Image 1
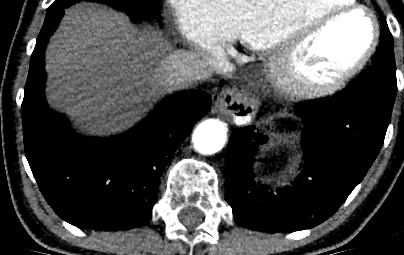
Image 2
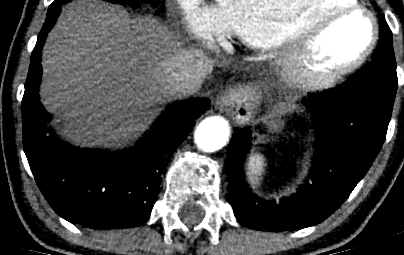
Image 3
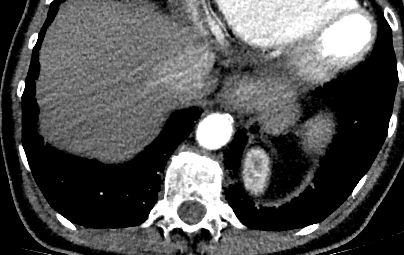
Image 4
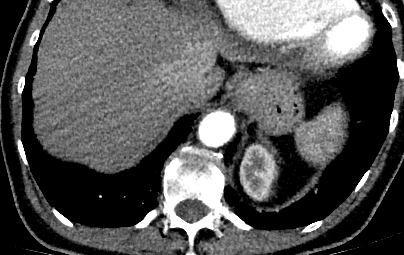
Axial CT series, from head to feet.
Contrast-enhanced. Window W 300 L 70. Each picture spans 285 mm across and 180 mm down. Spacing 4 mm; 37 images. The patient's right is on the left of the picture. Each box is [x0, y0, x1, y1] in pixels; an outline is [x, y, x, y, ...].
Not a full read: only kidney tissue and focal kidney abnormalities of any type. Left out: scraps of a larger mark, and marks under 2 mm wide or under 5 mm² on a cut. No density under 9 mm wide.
The left kidney comes into view on image 2. Image 2: left kidney [247, 153, 266, 180]. Images 1 to 4: no lesion recorded.
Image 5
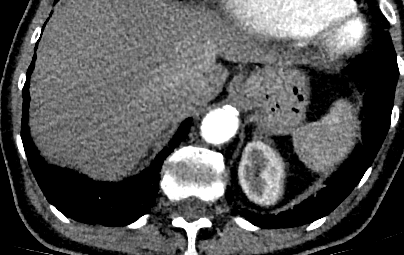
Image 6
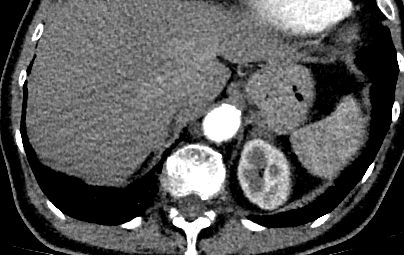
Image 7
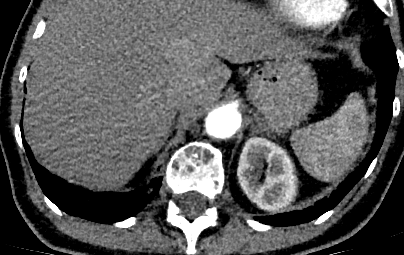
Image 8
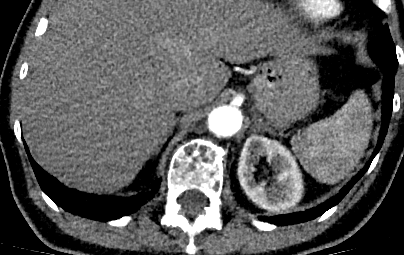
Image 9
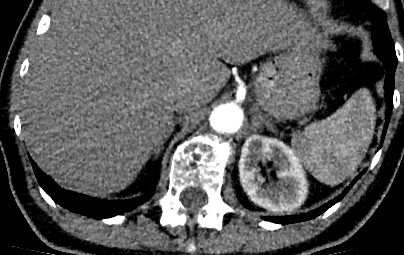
Image 9: left kidney [238, 134, 310, 213]. Images 5 to 9: no lesion recorded.
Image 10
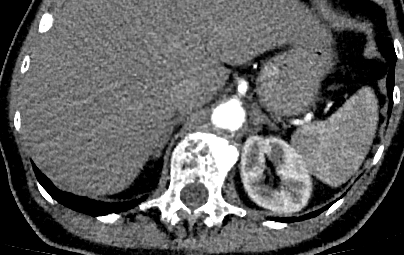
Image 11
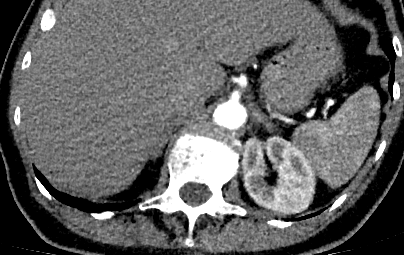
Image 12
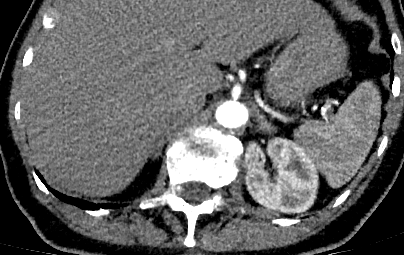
On image 12, left kidney [242, 135, 320, 215]. Images 10 to 12: no lesion recorded.
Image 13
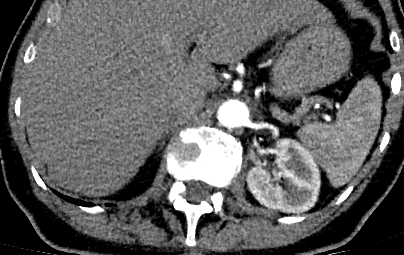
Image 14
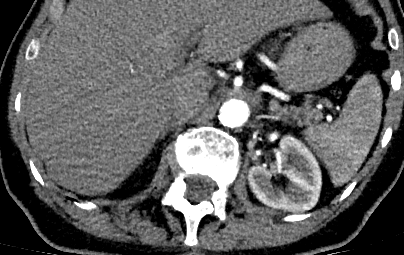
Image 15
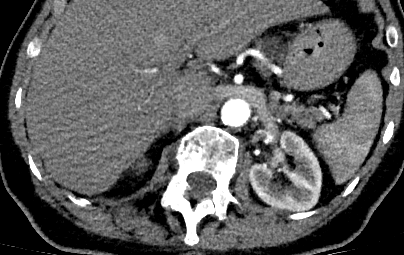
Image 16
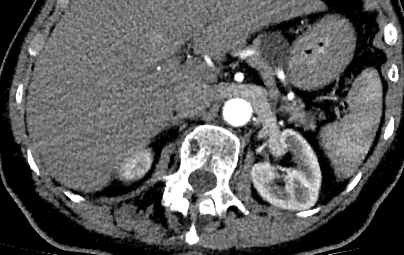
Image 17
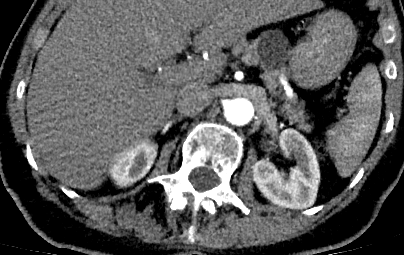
The right kidney comes into view on image 16. Image 15: left kidney [248, 130, 324, 213]. Images 13 to 17: no lesion recorded.
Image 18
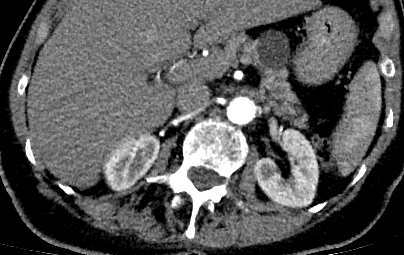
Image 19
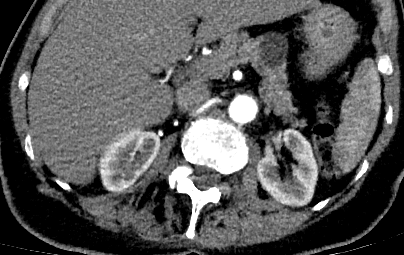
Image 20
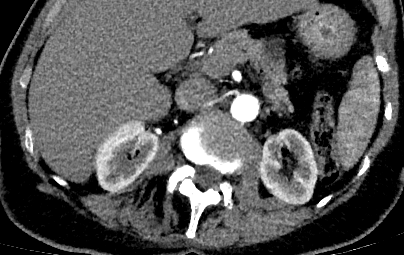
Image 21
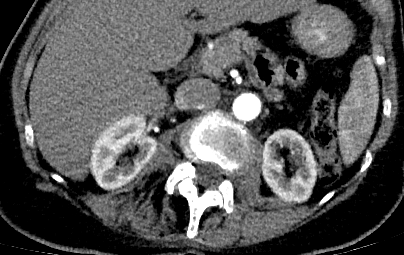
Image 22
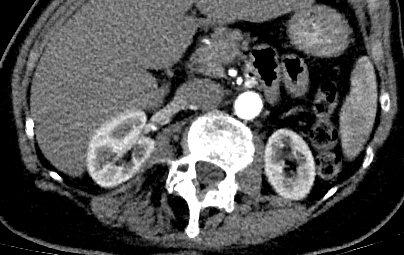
Image 21: right kidney [89, 116, 158, 191] and left kidney [261, 127, 318, 203]. Images 18 to 22: no lesion recorded.
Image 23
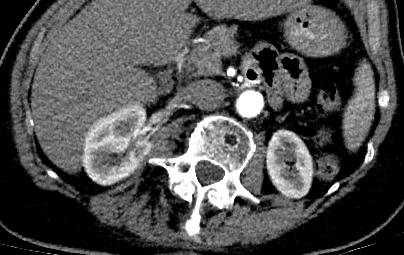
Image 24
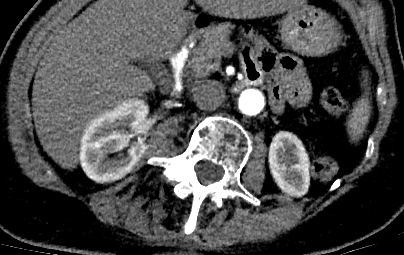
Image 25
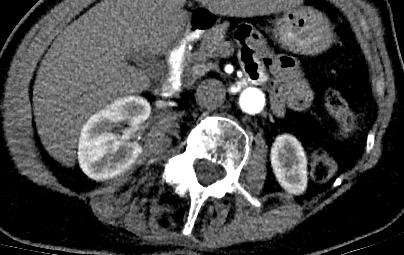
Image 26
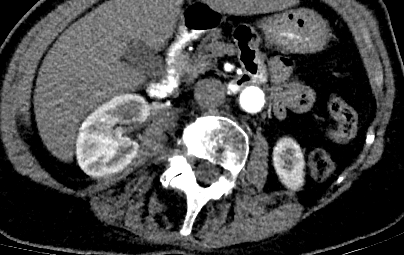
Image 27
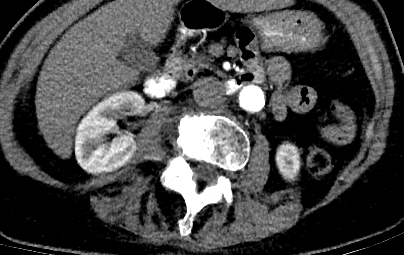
Image 25: right kidney [76, 95, 153, 182] and left kidney [270, 133, 309, 196]. Images 23 to 27: no lesion recorded.
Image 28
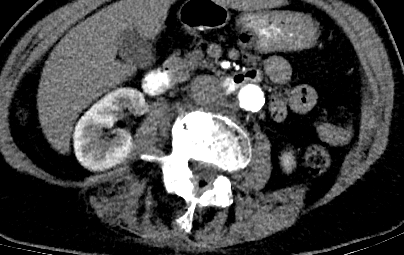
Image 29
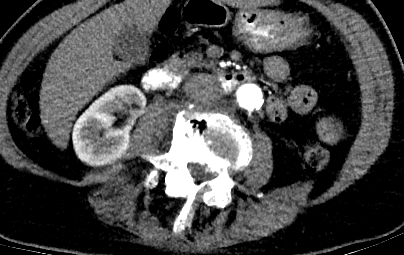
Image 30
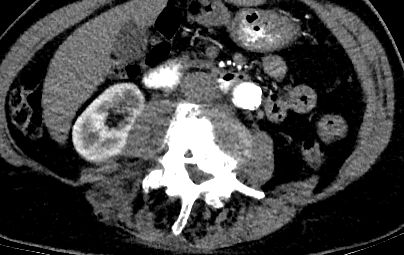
Image 28: right kidney [72, 86, 149, 173] and left kidney [279, 151, 296, 173]. Images 28 to 30: no lesion recorded. Left kidney: last seen on image 28.
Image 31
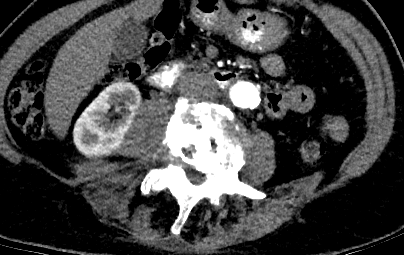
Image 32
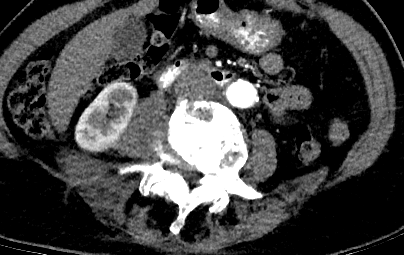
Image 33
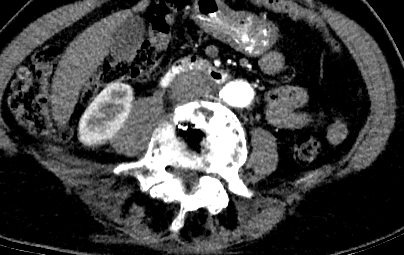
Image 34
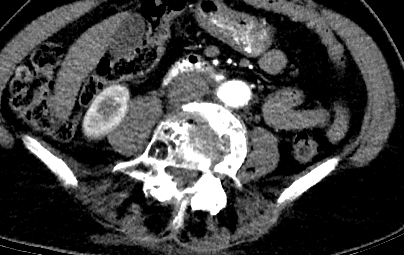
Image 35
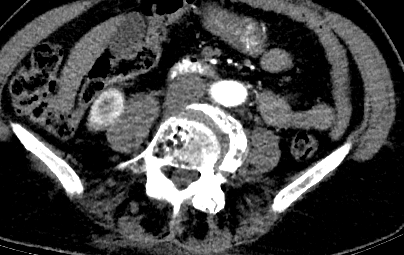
On image 33, right kidney [77, 81, 134, 146]. No lesion is marked on images 31 to 35.
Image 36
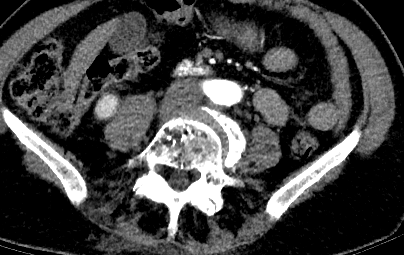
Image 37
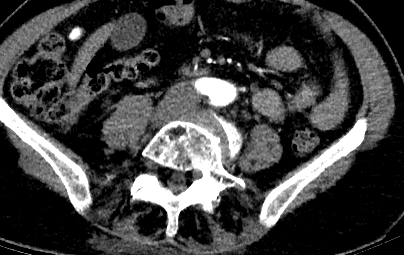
Image 36: right kidney [94, 93, 119, 121]. Images 36 to 37: no lesion recorded. The right kidney ends on image 36.
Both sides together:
Right kidney: about 10 cm long, about 110 mL of kidney tissue, no marked lesions.
The left kidney measures about 11 cm from pole to pole (tissue volume about 130 mL), with no marked lesions.